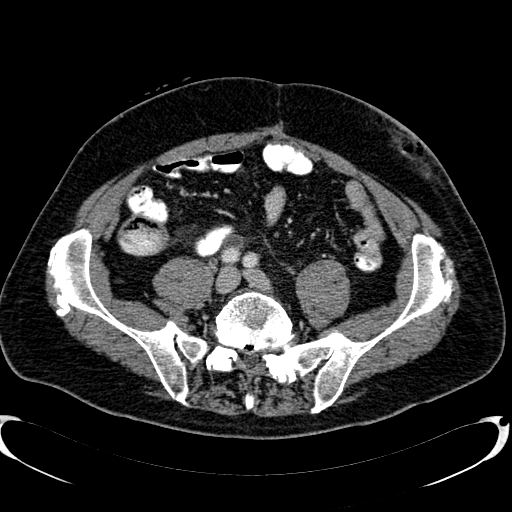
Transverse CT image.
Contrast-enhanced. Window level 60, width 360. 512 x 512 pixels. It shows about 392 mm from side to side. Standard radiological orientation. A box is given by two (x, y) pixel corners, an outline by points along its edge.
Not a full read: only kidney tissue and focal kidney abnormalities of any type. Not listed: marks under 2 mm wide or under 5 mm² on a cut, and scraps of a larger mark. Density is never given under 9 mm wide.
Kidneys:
No kidney is on this slice, which lies roughly 4 cm below the level of the kidneys.